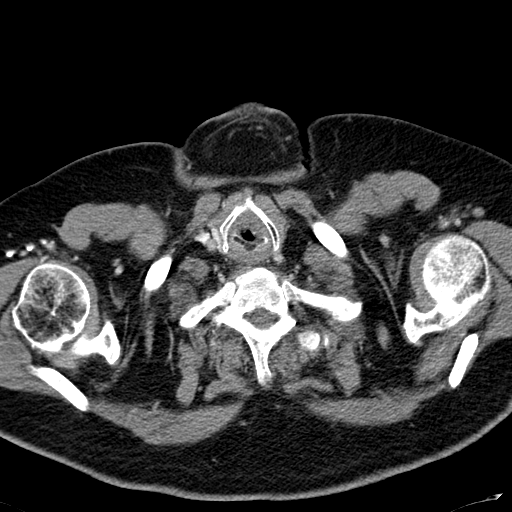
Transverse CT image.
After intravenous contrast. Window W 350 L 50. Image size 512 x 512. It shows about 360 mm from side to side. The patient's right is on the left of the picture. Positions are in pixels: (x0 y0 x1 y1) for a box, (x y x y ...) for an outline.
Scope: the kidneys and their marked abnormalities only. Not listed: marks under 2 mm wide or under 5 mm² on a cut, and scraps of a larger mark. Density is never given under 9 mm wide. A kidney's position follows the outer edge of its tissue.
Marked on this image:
No kidney is on this slice, which lies about 28 cm above the level of the kidneys.